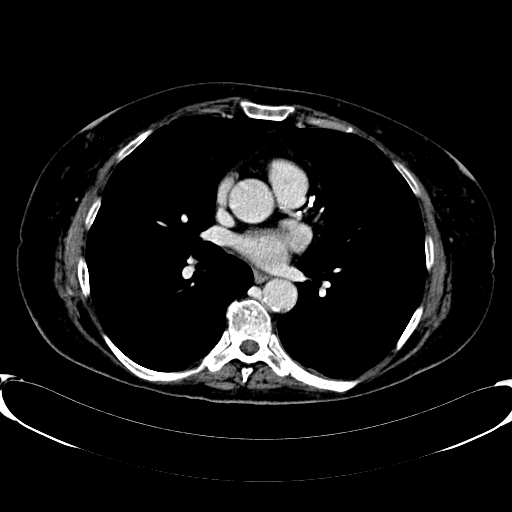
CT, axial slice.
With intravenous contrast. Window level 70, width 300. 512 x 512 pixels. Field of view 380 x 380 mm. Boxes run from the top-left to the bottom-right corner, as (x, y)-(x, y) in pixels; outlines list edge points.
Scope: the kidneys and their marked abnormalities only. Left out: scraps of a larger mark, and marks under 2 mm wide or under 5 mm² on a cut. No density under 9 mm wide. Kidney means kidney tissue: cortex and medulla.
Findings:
The slice lies above the level of the kidney, by roughly 16 cm; no kidney tissue is cut.